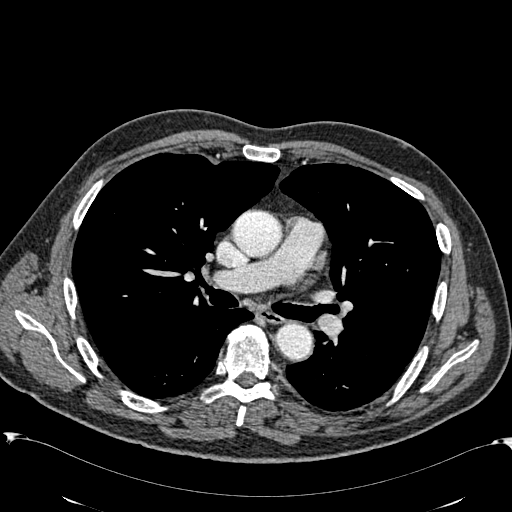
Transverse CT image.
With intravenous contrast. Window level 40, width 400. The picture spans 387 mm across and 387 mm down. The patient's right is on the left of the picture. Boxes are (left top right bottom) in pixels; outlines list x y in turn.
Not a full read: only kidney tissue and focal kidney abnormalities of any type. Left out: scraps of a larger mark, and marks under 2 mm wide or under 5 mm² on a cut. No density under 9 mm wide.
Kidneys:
This slice is roughly 14 cm above the level of the kidneys and shows no kidney.